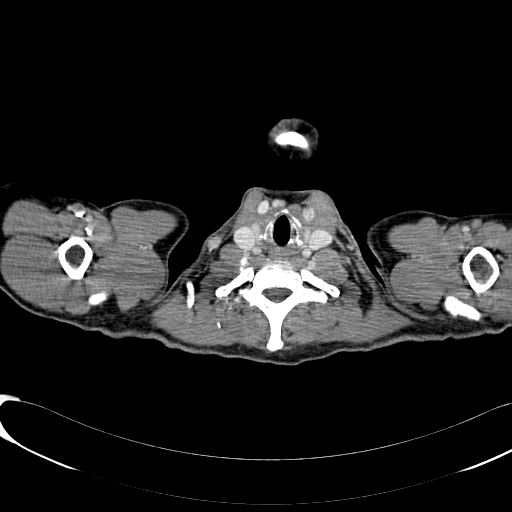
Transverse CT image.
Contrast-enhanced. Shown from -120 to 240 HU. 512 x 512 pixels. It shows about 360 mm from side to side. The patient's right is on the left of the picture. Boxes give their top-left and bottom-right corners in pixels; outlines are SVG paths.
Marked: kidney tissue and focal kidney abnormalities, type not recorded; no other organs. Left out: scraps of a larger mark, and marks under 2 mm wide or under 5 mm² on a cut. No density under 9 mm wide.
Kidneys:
The slice lies above the level of the kidneys, by about 27 cm; no kidney tissue is cut.